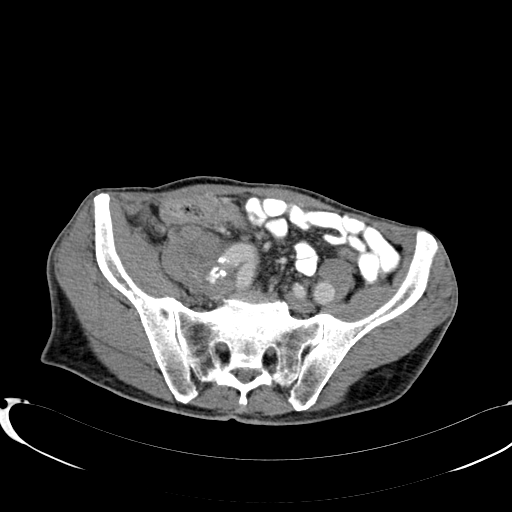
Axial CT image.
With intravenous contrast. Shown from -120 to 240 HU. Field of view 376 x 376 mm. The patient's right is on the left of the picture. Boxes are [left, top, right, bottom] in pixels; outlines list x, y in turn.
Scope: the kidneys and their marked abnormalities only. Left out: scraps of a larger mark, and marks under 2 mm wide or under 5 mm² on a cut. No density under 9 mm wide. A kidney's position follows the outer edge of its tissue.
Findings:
No kidney is on this slice, which lies about 10 cm below the level of the kidneys.